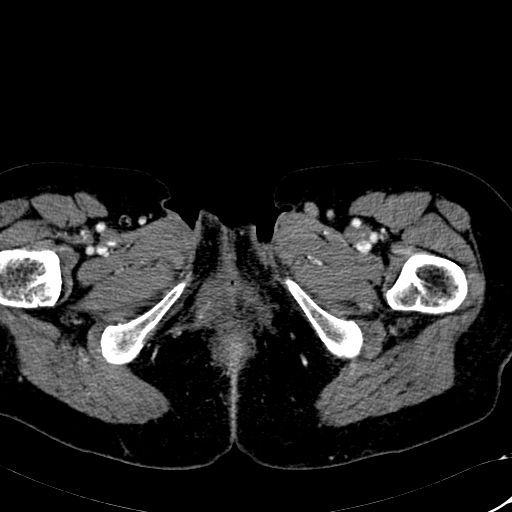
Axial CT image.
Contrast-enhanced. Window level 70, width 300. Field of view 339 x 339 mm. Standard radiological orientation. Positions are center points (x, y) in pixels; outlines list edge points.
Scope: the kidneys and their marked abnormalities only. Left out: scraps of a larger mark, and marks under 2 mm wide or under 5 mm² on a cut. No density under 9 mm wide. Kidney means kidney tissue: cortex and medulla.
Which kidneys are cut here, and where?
This slice is roughly 22 cm below the level of the kidney and shows no kidney.
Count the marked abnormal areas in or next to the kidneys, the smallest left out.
None.